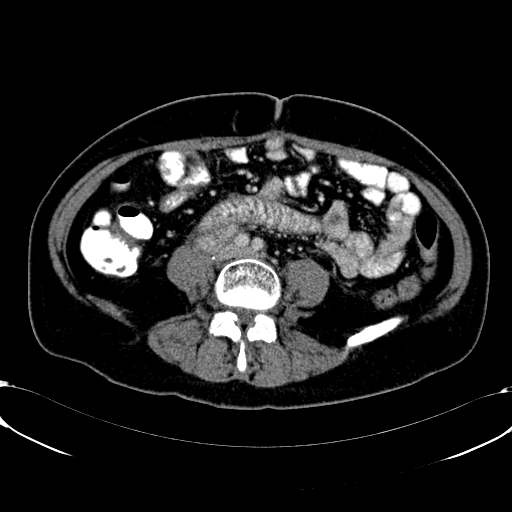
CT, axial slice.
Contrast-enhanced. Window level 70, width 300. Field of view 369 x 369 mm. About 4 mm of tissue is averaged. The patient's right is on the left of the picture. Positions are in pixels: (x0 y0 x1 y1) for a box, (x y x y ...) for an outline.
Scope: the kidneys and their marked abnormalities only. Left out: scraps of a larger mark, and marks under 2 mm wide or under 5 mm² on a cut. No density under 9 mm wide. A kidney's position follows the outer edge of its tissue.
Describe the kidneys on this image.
No kidney is on this slice, which lies roughly 3 cm below the level of the kidneys.